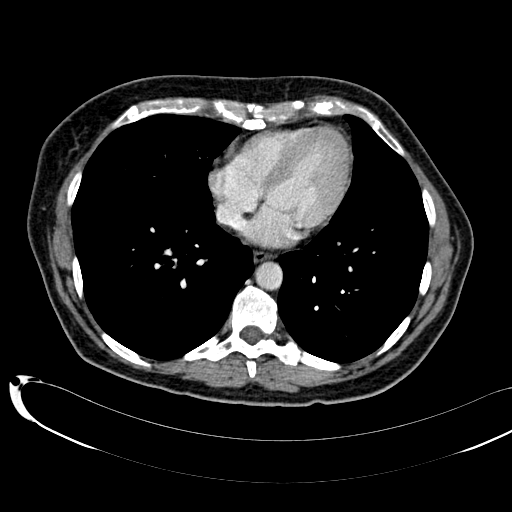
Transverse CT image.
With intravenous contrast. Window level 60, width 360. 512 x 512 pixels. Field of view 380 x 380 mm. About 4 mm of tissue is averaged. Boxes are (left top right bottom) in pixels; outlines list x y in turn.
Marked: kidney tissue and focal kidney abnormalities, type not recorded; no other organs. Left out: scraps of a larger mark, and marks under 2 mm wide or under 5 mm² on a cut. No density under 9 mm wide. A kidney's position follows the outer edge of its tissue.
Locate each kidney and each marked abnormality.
This slice is roughly 8 cm above the level of the kidneys and shows no kidney.